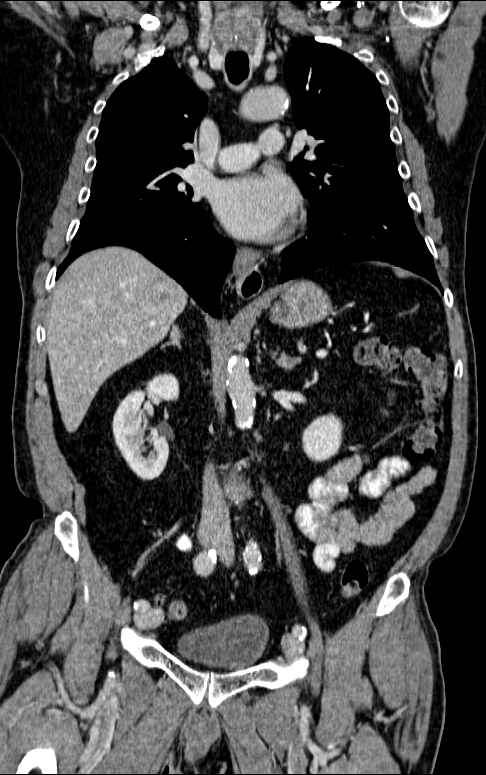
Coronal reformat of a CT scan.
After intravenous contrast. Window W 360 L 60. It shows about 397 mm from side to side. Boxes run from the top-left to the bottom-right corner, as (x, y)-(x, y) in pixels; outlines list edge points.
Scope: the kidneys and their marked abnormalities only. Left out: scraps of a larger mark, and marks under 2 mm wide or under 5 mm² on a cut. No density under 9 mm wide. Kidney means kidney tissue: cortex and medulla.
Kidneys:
Right kidney tissue: outline (160, 375) (172, 375) (176, 377) (178, 382) (178, 397) (173, 401) (167, 401) (164, 399) (160, 399) (157, 395) (148, 395) (147, 393) (144, 396) (143, 402) (140, 404) (141, 413) (137, 418) (144, 428) (143, 429) (145, 441) (143, 444) (143, 455) (145, 457) (152, 449) (150, 437) (156, 432) (158, 435) (161, 435) (167, 439) (169, 446) (168, 459) (163, 472) (156, 479) (146, 481) (135, 474) (119, 450) (114, 439) (113, 419) (114, 414) (118, 409) (118, 406) (127, 395) (133, 391) (145, 391) (149, 382) (153, 378) (158, 377). Left kidney tissue: outline (329, 413) (333, 413) (336, 417) (338, 417) (342, 424) (342, 437) (339, 450) (333, 457) (326, 461) (313, 461) (307, 456) (303, 450) (303, 432) (308, 427) (308, 425) (317, 417) (323, 417).
No focal lesion is recorded in either kidney on this cut.